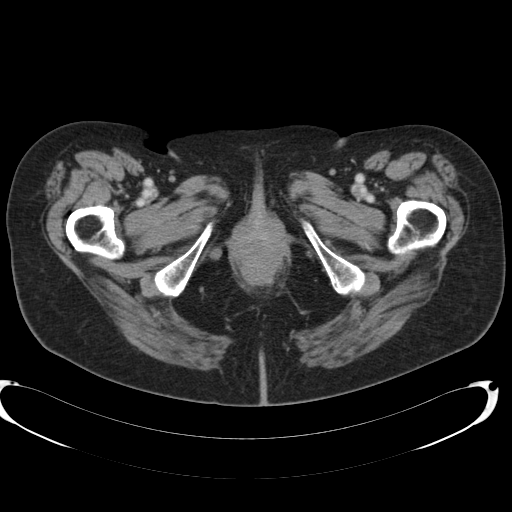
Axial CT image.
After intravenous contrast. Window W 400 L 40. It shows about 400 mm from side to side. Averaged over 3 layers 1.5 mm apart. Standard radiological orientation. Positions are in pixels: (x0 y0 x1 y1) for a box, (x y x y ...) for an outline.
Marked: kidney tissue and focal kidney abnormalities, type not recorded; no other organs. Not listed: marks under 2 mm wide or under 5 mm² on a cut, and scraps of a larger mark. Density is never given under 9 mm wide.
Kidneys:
The slice lies below the level of the kidneys, by roughly 19 cm; no kidney tissue is cut.